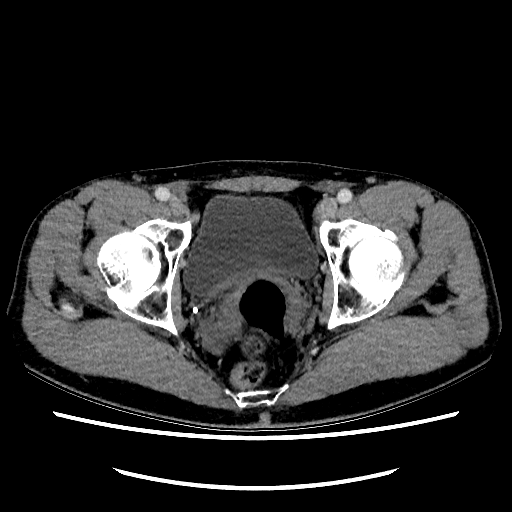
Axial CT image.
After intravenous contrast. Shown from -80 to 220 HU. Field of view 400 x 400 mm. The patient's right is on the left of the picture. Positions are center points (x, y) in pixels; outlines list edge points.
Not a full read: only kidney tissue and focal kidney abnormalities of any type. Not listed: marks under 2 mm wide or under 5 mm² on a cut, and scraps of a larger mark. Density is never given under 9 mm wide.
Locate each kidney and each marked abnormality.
No kidney is on this slice, which lies roughly 18 cm below the level of the kidneys.